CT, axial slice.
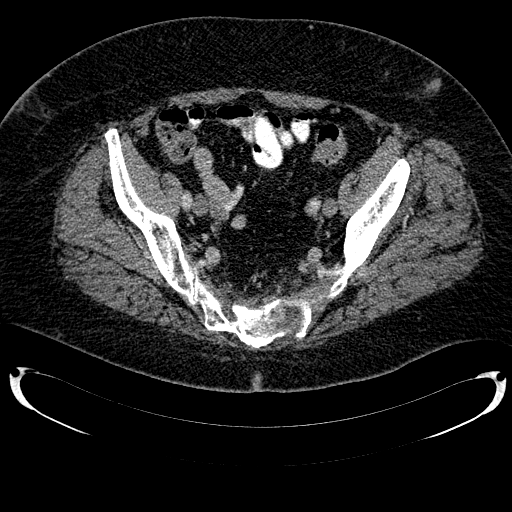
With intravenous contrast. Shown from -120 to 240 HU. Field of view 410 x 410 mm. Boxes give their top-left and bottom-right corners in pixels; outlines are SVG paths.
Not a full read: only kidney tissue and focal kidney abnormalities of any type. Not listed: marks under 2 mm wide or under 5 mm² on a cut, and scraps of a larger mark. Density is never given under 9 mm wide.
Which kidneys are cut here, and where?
No kidney is on this slice, which lies about 9 cm below the level of the kidney.
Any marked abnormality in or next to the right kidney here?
No.
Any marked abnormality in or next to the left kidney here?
No.